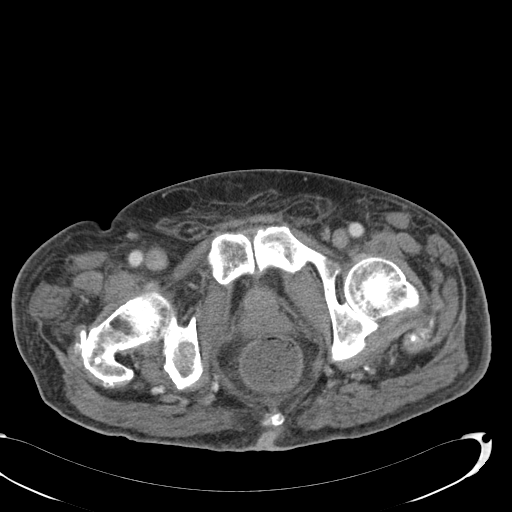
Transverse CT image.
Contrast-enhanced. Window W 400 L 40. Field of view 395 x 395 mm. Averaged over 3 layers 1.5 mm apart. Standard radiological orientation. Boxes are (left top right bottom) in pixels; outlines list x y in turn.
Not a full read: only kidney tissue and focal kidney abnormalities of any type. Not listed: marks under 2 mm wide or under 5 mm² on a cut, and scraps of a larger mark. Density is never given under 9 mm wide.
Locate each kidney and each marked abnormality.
This slice is about 14 cm below the level of the kidneys and shows no kidney.